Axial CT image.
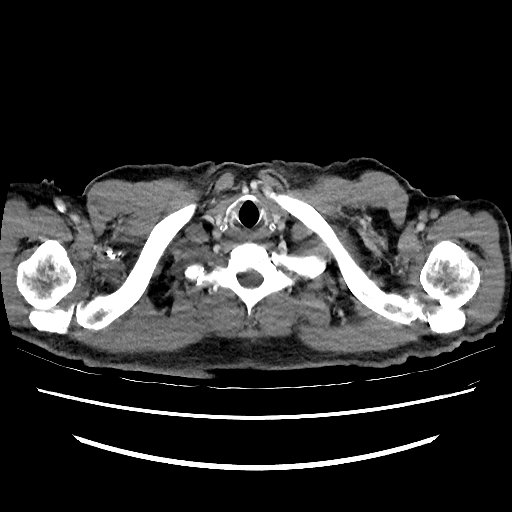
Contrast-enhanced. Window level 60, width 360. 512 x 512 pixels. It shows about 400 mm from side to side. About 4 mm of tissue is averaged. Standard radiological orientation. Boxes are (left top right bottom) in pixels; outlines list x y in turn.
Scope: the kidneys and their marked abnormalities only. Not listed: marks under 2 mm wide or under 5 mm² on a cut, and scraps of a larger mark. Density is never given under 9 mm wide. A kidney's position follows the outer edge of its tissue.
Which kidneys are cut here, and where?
This slice is about 24 cm above the level of the kidneys and shows no kidney.
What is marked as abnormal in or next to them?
None.